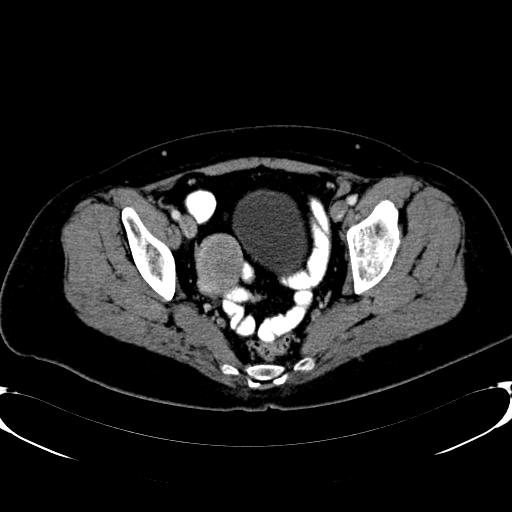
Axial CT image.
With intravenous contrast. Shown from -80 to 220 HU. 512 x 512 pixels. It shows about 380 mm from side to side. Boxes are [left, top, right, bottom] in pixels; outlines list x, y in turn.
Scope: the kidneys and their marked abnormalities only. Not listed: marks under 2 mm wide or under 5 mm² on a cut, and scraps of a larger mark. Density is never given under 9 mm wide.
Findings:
This slice is roughly 12 cm below the level of the kidney and shows no kidney.